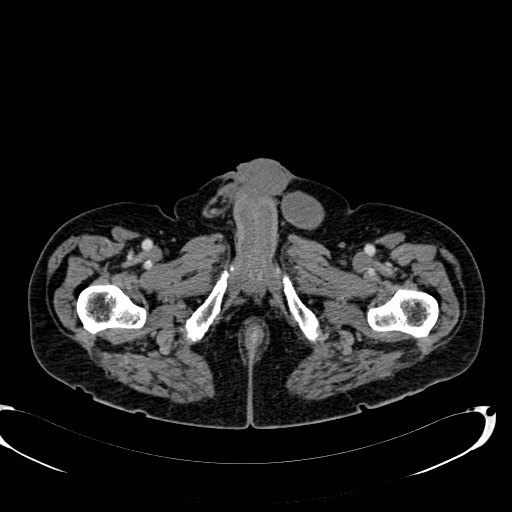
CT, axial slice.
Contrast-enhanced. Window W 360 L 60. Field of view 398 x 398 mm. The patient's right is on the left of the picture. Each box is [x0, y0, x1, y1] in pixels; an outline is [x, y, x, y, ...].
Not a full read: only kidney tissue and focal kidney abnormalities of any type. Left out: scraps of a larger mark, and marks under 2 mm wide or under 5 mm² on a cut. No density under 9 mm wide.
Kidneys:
The slice lies below the level of the kidneys, by about 25 cm; no kidney tissue is cut.